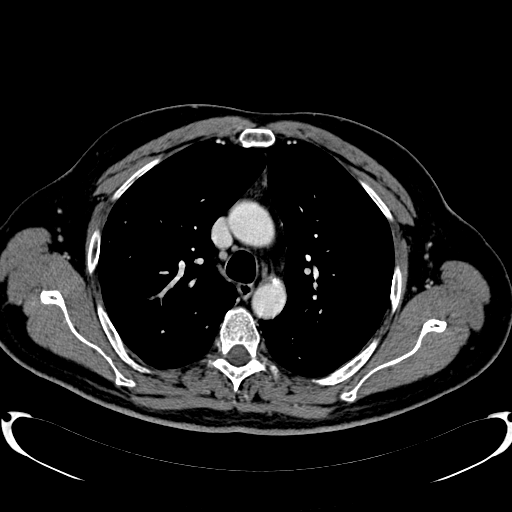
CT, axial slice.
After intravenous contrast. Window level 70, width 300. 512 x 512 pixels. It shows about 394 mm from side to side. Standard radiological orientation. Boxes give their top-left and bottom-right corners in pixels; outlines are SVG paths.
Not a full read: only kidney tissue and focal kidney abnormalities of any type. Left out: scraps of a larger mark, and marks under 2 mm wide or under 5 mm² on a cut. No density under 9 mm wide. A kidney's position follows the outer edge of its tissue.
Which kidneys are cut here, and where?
No kidney is on this slice, which lies roughly 18 cm above the level of the kidneys.
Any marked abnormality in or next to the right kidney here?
No.
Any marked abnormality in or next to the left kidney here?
No.